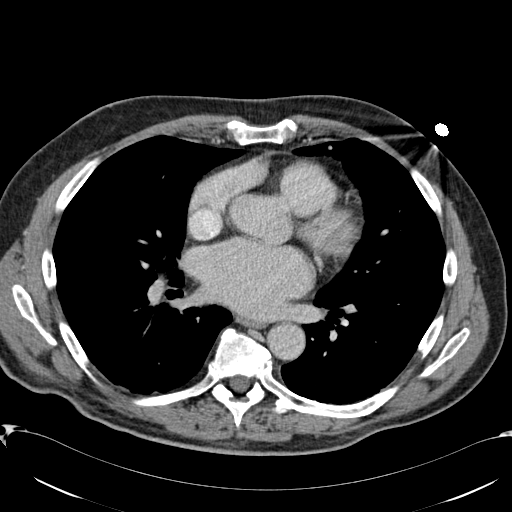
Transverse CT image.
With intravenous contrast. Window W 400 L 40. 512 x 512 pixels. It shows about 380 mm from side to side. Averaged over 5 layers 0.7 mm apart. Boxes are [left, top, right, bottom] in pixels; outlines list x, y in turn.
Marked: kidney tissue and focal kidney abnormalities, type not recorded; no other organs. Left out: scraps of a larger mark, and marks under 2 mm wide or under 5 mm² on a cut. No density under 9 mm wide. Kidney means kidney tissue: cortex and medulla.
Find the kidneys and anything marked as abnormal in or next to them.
The slice lies above the level of the kidney, by about 13 cm; no kidney tissue is cut.